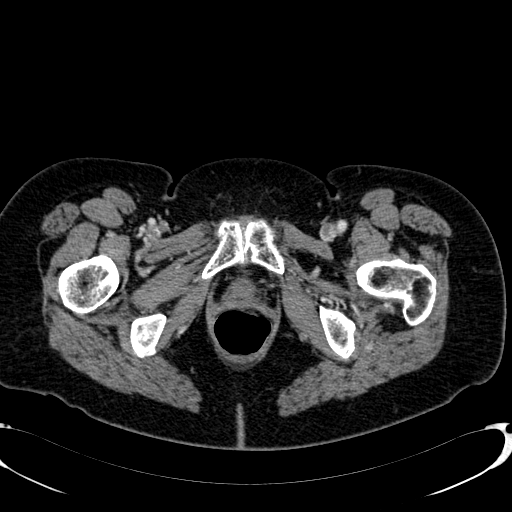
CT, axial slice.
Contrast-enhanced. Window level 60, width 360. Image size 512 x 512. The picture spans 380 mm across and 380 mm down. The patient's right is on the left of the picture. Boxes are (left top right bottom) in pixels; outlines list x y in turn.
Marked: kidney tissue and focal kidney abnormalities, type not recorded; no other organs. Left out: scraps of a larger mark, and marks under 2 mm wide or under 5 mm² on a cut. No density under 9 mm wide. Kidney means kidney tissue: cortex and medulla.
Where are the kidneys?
The slice lies below the level of the kidneys, by roughly 19 cm; no kidney tissue is cut.
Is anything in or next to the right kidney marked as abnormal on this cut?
No.
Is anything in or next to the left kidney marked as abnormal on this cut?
No.